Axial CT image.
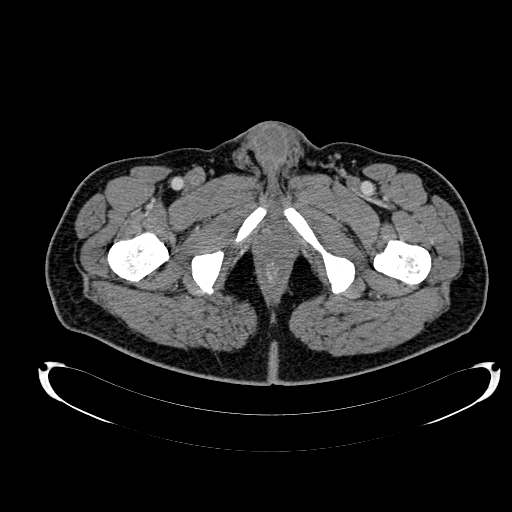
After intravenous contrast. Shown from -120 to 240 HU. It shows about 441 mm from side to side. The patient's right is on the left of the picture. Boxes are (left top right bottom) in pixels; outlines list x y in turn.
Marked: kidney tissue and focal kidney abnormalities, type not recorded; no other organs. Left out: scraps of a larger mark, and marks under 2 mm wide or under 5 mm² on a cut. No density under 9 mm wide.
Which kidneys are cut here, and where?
The slice lies below the level of the kidneys, by roughly 21 cm; no kidney tissue is cut.
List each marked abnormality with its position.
None.